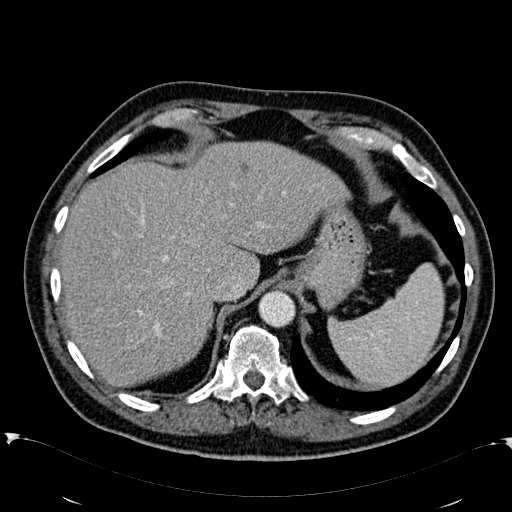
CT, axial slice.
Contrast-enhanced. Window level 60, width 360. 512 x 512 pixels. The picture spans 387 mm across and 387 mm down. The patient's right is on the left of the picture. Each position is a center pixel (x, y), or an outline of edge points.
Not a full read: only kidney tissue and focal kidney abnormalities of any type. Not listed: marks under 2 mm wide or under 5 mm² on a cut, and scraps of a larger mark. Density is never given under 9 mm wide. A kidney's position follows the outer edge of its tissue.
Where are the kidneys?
No kidney is on this slice, which lies less than 3 cm above the level of the kidneys.
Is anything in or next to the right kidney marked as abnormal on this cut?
No.
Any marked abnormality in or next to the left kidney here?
No.